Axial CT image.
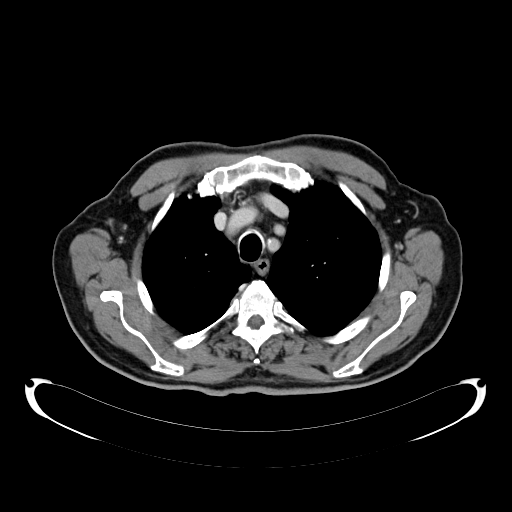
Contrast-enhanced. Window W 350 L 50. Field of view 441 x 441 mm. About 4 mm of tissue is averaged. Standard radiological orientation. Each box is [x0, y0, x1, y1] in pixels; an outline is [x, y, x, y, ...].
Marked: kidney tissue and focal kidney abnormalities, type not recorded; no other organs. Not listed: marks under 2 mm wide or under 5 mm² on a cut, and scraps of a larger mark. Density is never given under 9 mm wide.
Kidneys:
This slice is about 22 cm above the level of the kidneys and shows no kidney.